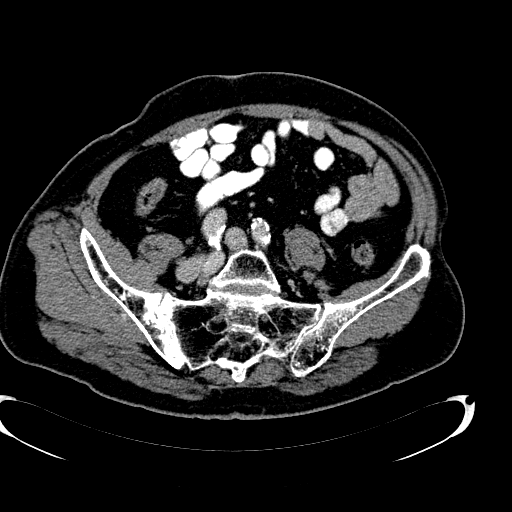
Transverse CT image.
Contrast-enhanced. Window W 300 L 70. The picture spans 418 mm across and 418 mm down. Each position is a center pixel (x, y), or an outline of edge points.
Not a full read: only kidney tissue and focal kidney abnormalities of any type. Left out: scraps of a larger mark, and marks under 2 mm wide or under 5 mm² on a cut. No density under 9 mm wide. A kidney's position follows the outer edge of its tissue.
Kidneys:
This slice is roughly 6 cm below the level of the kidneys and shows no kidney.